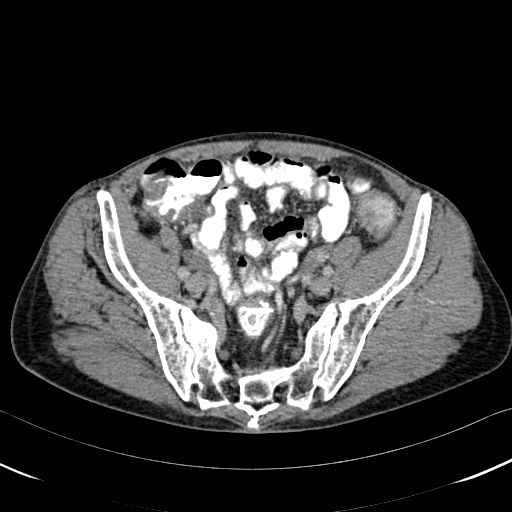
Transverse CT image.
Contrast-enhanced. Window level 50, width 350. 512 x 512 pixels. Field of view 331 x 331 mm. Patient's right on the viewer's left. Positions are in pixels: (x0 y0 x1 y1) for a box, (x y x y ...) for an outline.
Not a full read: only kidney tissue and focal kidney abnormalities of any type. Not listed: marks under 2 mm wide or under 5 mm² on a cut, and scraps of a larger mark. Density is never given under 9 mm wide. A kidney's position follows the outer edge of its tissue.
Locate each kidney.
No kidney is on this slice, which lies about 4 cm below the level of the kidneys.
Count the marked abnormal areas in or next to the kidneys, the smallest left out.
None.